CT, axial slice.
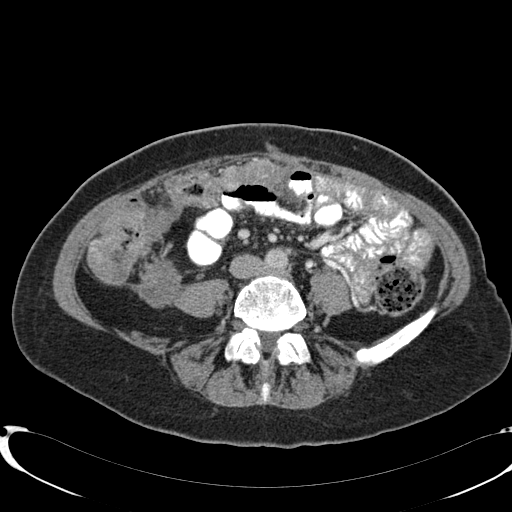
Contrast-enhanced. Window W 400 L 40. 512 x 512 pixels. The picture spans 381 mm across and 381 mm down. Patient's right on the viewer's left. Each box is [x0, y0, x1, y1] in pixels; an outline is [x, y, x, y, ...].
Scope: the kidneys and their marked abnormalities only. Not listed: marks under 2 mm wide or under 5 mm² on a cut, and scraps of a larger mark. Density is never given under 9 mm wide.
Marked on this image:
This slice is less than 3 cm below the level of the kidneys and shows no kidney.